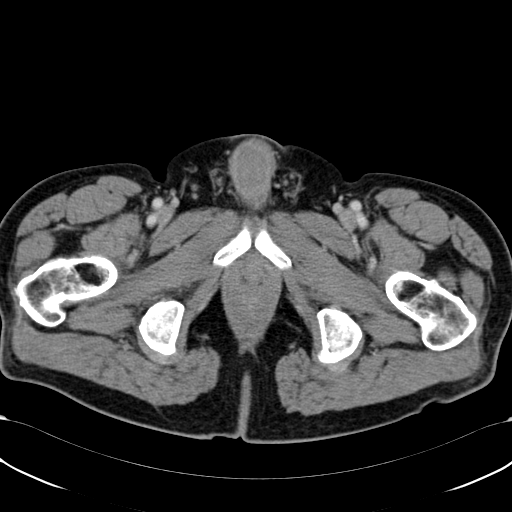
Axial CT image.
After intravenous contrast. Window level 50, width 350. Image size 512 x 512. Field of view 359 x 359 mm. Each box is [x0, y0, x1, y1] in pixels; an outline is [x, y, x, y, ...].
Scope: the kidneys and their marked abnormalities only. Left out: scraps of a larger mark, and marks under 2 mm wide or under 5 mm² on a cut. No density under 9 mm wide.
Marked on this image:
The slice lies below the level of the kidneys, by about 19 cm; no kidney tissue is cut.